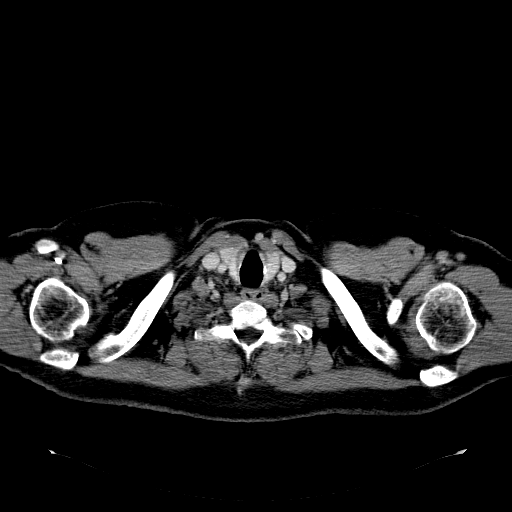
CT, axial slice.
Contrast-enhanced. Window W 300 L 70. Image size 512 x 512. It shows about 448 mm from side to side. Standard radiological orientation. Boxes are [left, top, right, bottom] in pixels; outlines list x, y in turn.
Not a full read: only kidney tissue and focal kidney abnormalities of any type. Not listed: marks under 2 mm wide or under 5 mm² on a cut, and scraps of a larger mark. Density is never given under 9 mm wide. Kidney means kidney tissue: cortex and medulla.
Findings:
The slice lies above the level of the kidneys, by about 30 cm; no kidney tissue is cut.